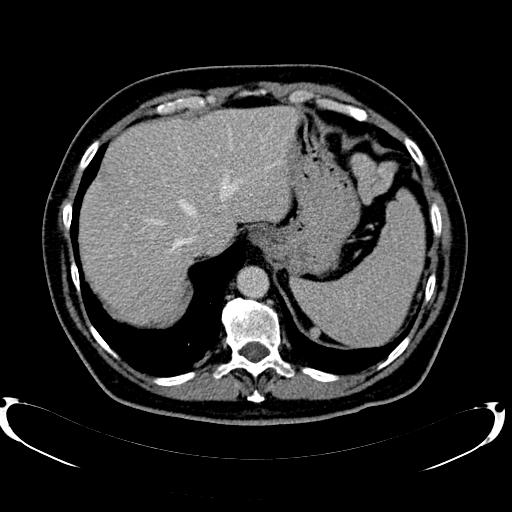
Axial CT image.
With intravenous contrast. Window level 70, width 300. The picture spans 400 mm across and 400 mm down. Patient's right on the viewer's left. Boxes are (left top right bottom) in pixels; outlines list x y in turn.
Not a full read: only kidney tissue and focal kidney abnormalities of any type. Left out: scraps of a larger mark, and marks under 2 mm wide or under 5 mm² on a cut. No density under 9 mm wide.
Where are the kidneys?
No kidney is on this slice, which lies less than 3 cm above the level of the kidneys.
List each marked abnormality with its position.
None.